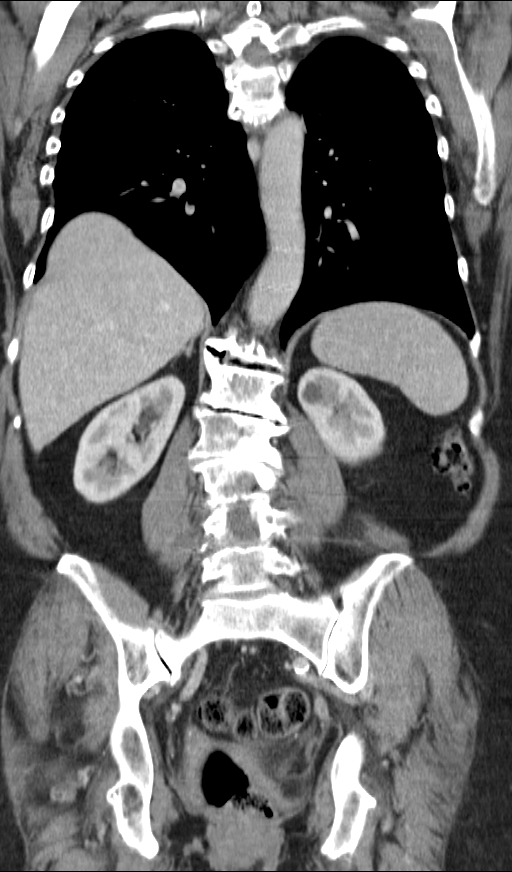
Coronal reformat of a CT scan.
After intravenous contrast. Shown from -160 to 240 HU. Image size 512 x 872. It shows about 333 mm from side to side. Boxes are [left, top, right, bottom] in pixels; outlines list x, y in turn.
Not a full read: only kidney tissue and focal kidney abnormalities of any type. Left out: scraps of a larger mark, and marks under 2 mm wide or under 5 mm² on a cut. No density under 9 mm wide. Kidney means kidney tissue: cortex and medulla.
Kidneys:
Right kidney tissue: [71, 372, 187, 505]. Left kidney [296, 365, 386, 465].
| Finding | Site and notes | Size | Density | Location |
|---|---|---|---|---|
| abnormality, left kidney | medial upper pole | 17 mm | attenuation near 10 HU, hypodense to the adjacent parenchyma (110 HU) | [300, 379, 324, 407] |
The right kidney shows no marked abnormality here.